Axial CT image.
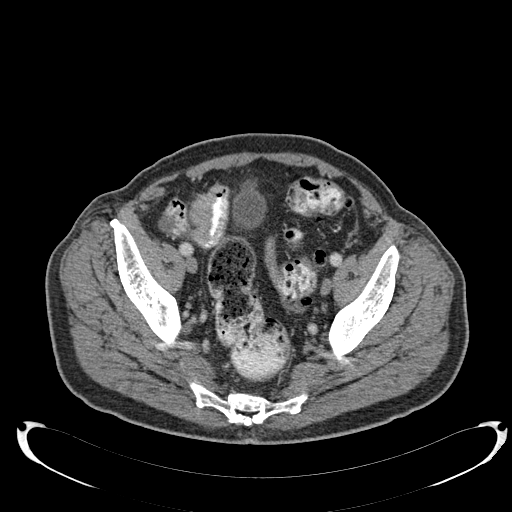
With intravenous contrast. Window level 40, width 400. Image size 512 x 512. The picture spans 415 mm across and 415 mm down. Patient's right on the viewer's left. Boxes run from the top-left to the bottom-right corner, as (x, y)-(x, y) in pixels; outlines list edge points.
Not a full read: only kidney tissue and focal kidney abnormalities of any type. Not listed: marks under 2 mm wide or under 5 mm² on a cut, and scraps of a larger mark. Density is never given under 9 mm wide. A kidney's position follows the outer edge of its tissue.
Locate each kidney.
The slice lies below the level of the kidneys, by about 10 cm; no kidney tissue is cut.
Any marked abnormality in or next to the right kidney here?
No.
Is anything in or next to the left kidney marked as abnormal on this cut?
No.